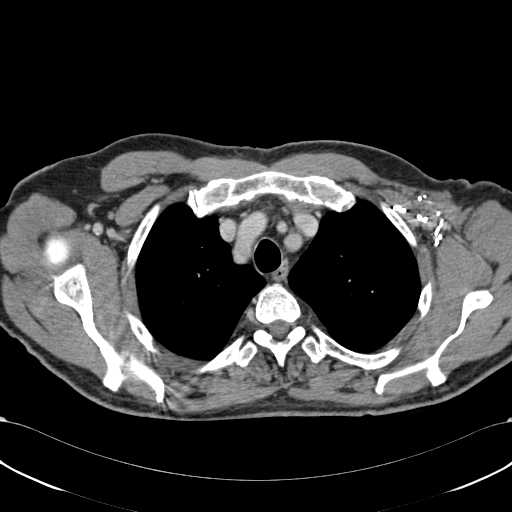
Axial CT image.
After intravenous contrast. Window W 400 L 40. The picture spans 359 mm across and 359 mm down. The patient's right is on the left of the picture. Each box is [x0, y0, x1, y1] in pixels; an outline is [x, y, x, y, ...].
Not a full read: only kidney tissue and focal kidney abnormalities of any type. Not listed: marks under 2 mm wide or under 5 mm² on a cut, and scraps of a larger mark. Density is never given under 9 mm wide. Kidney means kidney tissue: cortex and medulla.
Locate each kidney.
No kidney is on this slice, which lies about 24 cm above the level of the kidneys.
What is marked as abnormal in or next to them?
None.